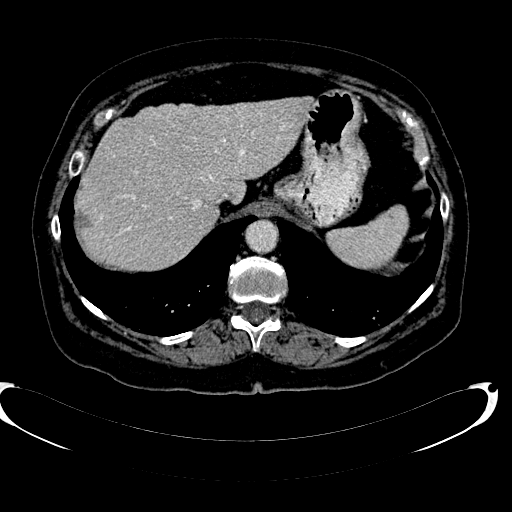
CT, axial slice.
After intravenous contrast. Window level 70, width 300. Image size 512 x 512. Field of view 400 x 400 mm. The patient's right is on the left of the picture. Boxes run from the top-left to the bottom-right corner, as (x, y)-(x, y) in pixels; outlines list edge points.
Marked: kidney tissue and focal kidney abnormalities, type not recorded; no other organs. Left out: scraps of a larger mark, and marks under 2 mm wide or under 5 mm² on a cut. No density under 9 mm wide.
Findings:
This slice is about 3 cm above the level of the kidneys and shows no kidney.